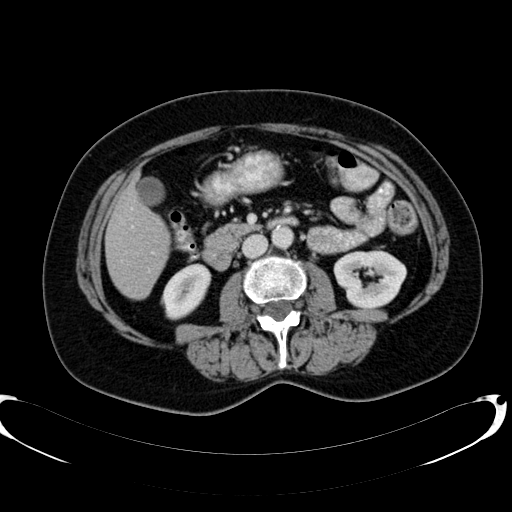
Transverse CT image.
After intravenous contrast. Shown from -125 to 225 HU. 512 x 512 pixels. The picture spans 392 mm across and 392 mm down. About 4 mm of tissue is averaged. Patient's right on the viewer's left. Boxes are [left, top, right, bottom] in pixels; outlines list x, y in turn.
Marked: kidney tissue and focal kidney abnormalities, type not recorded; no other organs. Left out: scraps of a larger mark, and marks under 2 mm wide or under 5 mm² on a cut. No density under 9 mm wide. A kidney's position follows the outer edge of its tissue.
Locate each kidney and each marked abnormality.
Right kidney [160, 262, 212, 322], at the level of its lower pole. Left kidney tissue: [332, 249, 408, 310].
No focal abnormality is marked in either kidney on this image.